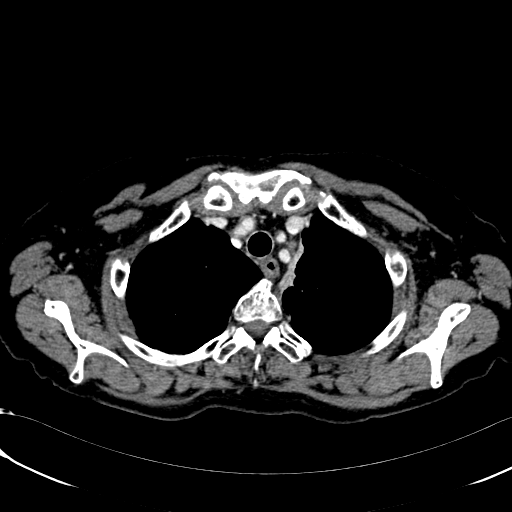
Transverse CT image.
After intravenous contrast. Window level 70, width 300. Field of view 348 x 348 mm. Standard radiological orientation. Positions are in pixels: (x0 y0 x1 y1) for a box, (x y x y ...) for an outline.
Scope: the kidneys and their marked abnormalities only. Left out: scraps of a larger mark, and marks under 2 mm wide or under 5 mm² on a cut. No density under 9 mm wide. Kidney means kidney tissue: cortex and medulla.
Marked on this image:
The slice lies above the level of the kidneys, by roughly 23 cm; no kidney tissue is cut.